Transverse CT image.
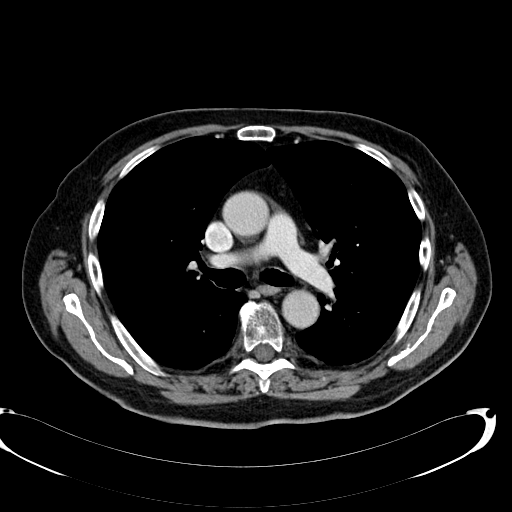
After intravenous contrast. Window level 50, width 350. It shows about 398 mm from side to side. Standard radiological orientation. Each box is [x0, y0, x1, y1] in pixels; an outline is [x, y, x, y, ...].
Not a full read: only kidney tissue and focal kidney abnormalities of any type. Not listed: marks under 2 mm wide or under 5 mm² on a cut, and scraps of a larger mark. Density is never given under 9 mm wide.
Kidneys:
No kidney is on this slice, which lies roughly 16 cm above the level of the kidneys.